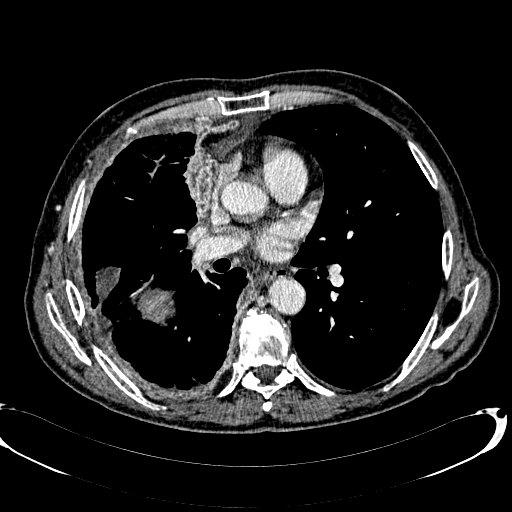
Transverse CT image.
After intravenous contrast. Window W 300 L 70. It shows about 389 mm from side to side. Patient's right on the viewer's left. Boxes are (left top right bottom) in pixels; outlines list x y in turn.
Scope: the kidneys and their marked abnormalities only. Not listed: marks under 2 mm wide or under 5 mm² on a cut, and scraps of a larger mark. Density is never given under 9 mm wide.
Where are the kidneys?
No kidney is on this slice, which lies roughly 13 cm above the level of the kidney.
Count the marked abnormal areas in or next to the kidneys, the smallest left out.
None.